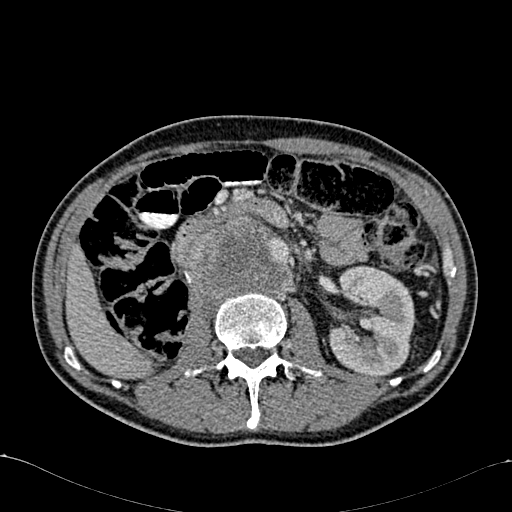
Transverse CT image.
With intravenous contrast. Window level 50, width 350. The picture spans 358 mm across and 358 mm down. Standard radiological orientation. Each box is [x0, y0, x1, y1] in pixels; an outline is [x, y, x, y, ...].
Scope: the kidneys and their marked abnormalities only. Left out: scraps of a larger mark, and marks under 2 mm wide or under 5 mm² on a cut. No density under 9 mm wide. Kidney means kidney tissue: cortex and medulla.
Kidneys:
There is no right kidney. Left kidney [327, 264, 417, 378], cut through its middle third.
No focal abnormality is recorded in the left kidney on this cut.